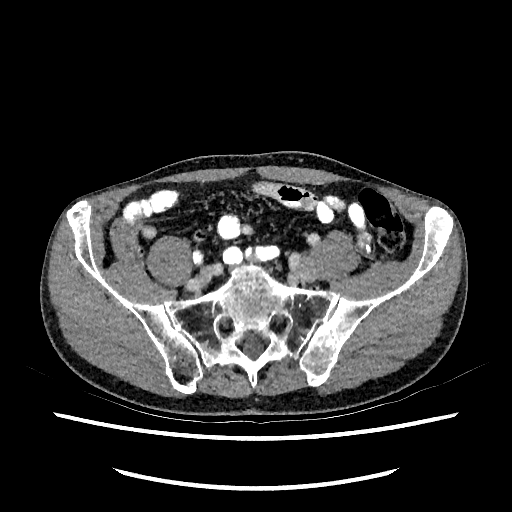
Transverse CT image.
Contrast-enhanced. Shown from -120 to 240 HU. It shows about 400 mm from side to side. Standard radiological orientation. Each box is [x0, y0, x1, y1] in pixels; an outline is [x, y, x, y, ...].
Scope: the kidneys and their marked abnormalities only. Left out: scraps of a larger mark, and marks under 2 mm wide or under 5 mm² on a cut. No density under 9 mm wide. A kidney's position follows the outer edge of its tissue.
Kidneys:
This slice is about 9 cm below the level of the kidneys and shows no kidney.